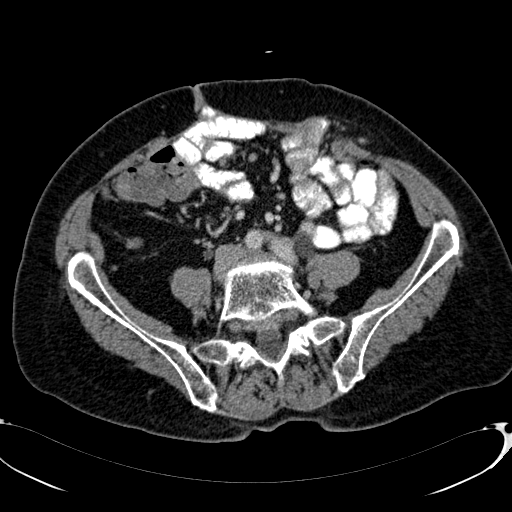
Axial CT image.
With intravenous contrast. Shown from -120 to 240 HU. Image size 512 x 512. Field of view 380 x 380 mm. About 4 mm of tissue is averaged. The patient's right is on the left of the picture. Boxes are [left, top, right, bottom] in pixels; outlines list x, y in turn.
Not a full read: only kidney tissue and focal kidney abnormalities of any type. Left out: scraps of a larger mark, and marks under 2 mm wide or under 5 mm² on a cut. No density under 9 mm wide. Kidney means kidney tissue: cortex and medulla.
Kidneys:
The slice lies below the level of the kidneys, by less than 3 cm; no kidney tissue is cut.